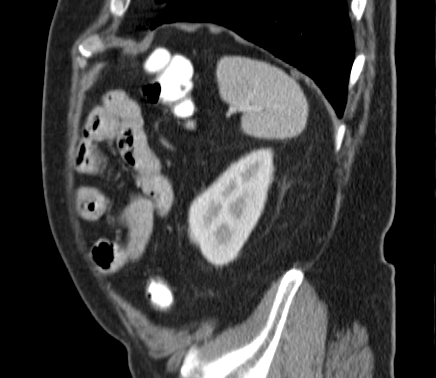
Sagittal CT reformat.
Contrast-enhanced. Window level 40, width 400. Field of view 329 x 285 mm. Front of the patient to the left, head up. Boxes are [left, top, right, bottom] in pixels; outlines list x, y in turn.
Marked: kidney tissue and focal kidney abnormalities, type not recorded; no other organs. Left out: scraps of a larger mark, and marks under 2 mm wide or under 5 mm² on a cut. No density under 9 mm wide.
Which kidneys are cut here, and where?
Left kidney tissue: outline [259, 149, 272, 150, 274, 165, 273, 181, 269, 188, 263, 212, 238, 256, 229, 264, 222, 267, 216, 267, 212, 265, 204, 257, 198, 246, 191, 240, 189, 236, 188, 218, 190, 206, 193, 201, 204, 190, 207, 189, 230, 165, 246, 154].
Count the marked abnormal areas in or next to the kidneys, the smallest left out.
None.
No focal abnormality is marked in the left kidney on this image.